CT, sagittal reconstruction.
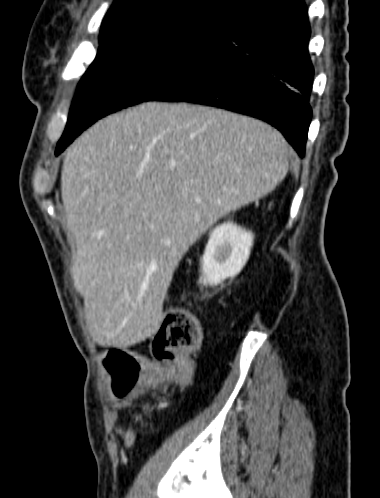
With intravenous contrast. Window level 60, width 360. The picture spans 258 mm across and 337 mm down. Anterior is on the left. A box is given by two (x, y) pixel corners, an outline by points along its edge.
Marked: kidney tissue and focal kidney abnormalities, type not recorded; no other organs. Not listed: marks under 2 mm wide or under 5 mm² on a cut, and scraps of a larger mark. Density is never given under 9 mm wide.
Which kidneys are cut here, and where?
Right kidney tissue: (197, 219)-(256, 290).
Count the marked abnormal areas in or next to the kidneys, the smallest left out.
None.
No abnormality is recorded in the right kidney on this cut.